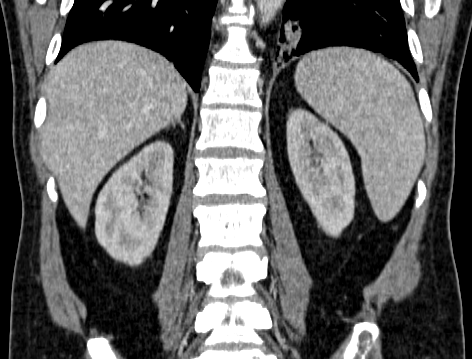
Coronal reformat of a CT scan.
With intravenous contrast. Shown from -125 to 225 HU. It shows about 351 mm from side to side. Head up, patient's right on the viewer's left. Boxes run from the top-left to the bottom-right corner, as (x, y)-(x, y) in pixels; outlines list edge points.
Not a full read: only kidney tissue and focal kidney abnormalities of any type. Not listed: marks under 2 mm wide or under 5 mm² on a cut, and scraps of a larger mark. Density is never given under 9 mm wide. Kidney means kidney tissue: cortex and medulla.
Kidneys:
Right kidney tissue: outline (158, 139) (164, 139) (167, 141) (172, 147) (173, 151) (173, 185) (170, 203) (163, 227) (161, 229) (155, 247) (151, 254) (143, 264) (139, 266) (130, 266) (118, 260) (114, 260) (108, 251) (100, 243) (95, 232) (95, 208) (99, 194) (113, 173) (119, 167) (127, 163) (134, 155) (136, 155) (150, 143). Left kidney tissue: outline (293, 109) (305, 109) (330, 127) (341, 140) (350, 158) (352, 172) (354, 174) (355, 179) (355, 214) (352, 222) (339, 236) (329, 236) (320, 227) (294, 179) (293, 172) (289, 163) (288, 143) (286, 141) (286, 123) (288, 121) (290, 111).
No focal abnormality is marked in either kidney on this image.